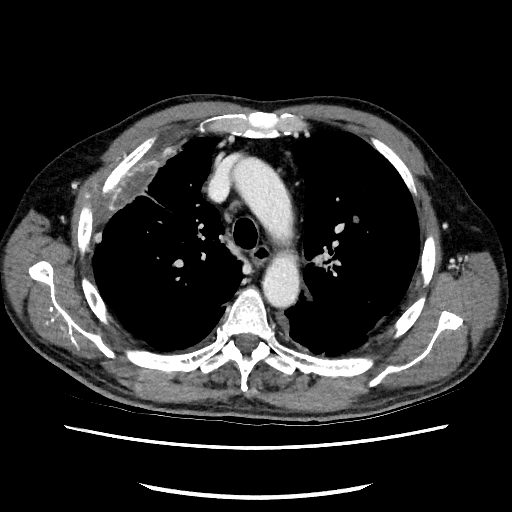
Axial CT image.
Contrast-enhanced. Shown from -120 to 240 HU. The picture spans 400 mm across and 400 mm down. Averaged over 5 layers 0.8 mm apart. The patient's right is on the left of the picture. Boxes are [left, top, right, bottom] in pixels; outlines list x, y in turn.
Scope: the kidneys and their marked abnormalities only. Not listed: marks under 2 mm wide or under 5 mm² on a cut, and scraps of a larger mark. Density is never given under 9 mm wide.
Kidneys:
No kidney is on this slice, which lies roughly 17 cm above the level of the kidneys.